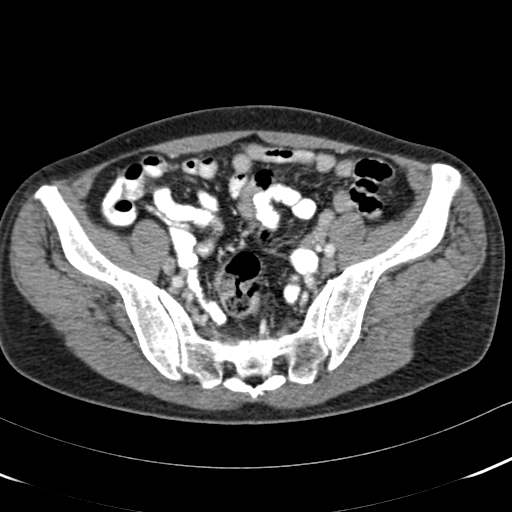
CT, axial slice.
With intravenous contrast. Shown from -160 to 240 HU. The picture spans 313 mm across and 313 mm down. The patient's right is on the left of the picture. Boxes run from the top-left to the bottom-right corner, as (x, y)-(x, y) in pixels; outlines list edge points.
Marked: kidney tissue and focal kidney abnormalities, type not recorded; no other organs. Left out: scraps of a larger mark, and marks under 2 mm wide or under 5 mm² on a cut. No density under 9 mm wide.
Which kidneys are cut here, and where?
The slice lies below the level of the kidneys, by roughly 10 cm; no kidney tissue is cut.
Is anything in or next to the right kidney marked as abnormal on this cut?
No.
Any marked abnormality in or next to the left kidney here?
No.